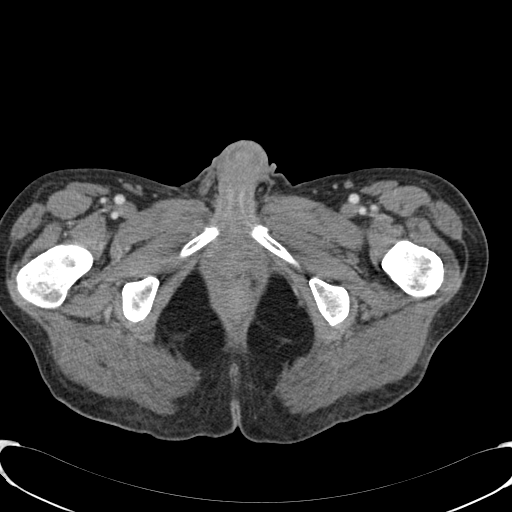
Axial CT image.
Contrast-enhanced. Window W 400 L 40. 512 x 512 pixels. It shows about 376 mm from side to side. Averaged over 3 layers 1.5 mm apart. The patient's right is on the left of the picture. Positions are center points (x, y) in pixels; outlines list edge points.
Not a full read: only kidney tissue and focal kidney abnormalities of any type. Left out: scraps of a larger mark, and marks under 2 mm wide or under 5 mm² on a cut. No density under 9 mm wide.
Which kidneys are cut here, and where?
This slice is about 20 cm below the level of the kidneys and shows no kidney.
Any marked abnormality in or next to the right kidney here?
No.
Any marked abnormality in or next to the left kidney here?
No.